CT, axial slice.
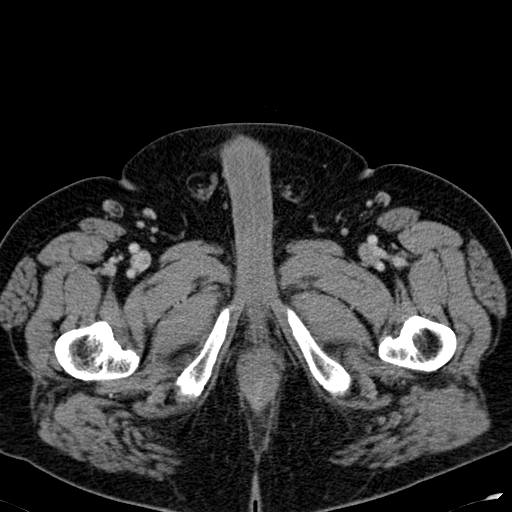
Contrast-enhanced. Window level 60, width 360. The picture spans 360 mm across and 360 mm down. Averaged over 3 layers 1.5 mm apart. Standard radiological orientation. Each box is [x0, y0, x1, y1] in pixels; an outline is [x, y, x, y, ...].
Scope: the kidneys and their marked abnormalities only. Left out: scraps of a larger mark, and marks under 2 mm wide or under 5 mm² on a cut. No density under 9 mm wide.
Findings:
No kidney is on this slice, which lies about 25 cm below the level of the kidneys.